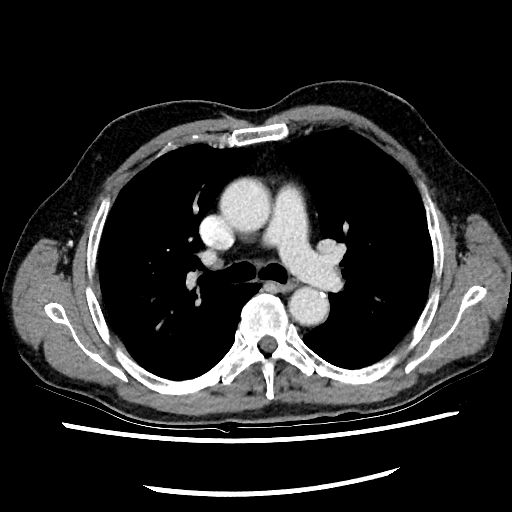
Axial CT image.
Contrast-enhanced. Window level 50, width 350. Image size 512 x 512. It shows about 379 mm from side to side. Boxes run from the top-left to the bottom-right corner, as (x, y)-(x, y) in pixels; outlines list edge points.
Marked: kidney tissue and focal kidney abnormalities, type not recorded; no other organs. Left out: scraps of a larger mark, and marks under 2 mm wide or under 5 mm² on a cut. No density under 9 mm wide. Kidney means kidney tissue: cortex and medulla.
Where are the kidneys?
This slice is about 18 cm above the level of the kidneys and shows no kidney.
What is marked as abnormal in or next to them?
None.